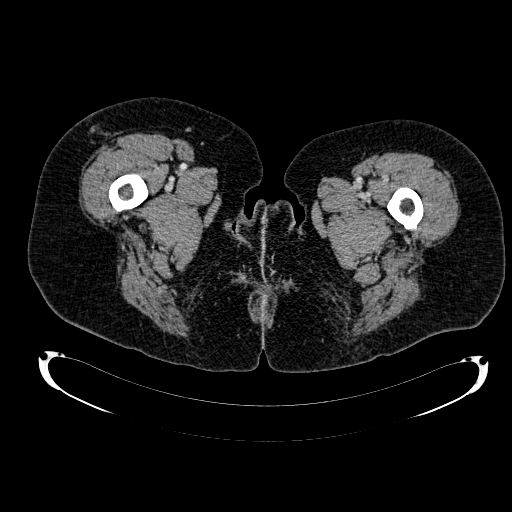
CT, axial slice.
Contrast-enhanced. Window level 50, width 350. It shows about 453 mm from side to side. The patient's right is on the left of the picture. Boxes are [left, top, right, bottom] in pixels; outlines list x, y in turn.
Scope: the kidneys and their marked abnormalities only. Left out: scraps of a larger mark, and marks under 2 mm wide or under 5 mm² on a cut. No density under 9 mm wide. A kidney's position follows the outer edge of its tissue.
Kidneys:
The slice lies below the level of the kidneys, by about 25 cm; no kidney tissue is cut.